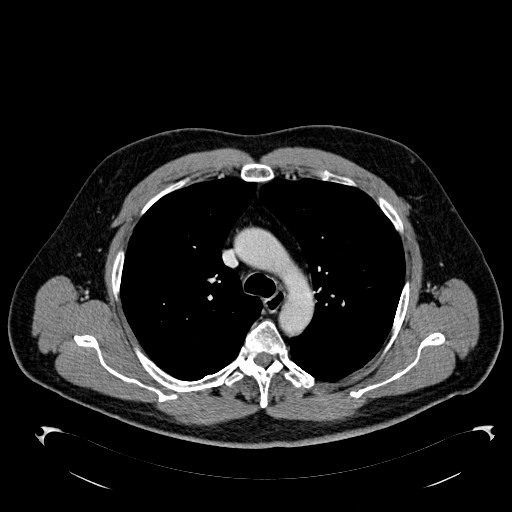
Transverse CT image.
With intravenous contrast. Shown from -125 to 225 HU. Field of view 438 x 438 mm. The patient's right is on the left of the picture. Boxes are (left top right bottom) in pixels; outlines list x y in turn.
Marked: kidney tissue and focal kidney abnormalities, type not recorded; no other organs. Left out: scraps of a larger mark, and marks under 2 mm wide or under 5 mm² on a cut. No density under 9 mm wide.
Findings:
This slice is about 20 cm above the level of the kidneys and shows no kidney.